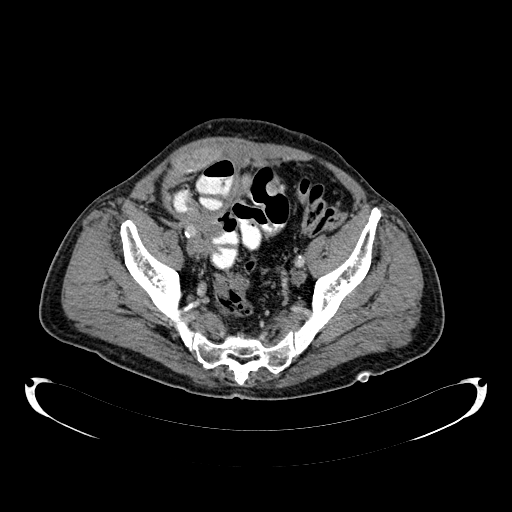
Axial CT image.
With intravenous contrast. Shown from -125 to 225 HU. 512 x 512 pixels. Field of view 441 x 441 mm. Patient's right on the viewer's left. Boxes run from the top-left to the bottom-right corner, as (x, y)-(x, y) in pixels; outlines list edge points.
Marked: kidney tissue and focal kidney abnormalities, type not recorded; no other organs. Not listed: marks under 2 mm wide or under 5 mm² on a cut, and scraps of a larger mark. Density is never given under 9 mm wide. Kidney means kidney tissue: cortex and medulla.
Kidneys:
The slice lies below the level of the kidneys, by roughly 7 cm; no kidney tissue is cut.